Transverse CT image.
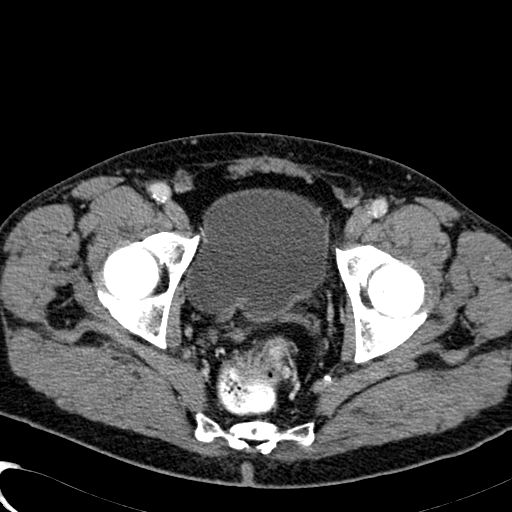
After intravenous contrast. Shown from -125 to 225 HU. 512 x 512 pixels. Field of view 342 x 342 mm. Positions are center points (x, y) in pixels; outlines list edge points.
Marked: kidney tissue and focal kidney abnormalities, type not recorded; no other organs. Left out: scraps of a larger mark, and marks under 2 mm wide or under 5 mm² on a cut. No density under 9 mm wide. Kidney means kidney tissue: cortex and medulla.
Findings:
This slice is about 13 cm below the level of the kidneys and shows no kidney.